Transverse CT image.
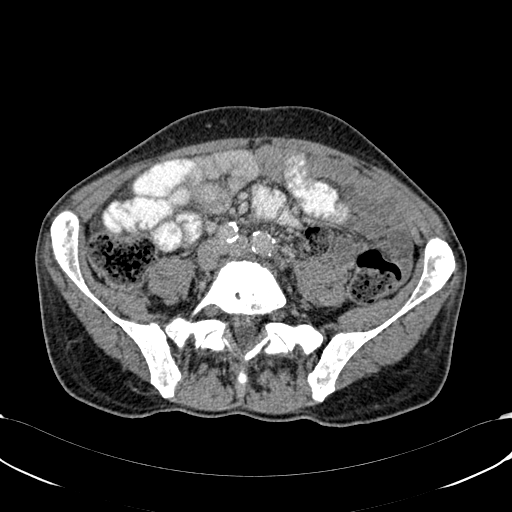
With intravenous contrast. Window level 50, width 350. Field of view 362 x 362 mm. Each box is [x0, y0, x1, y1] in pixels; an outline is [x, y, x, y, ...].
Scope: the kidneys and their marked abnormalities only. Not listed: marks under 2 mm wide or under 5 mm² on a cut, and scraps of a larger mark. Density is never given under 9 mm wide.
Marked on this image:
No kidney is on this slice, which lies roughly 4 cm below the level of the kidneys.